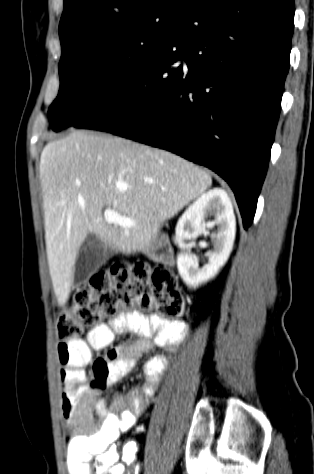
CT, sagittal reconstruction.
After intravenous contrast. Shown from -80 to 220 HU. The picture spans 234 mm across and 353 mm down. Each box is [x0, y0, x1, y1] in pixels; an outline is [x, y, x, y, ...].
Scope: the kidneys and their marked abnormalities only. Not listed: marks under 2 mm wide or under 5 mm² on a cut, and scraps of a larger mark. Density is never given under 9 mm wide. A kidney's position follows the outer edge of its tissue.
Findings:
Right kidney tissue: [174, 185, 238, 290].
No focal abnormality is recorded in the right kidney on this cut.